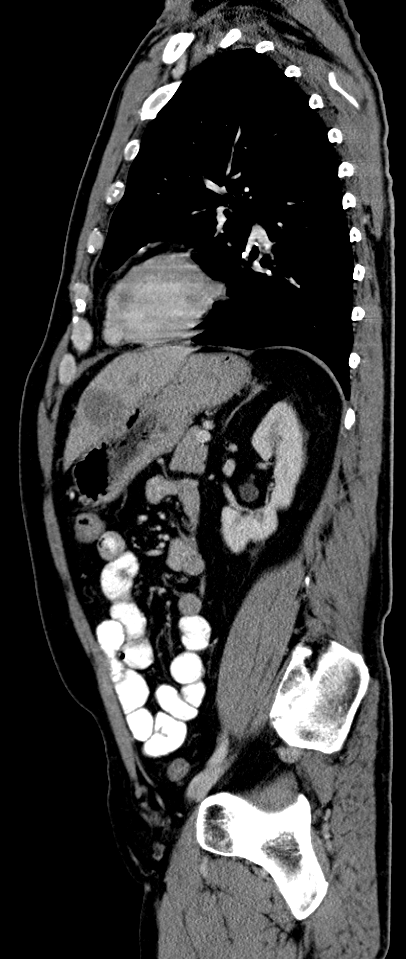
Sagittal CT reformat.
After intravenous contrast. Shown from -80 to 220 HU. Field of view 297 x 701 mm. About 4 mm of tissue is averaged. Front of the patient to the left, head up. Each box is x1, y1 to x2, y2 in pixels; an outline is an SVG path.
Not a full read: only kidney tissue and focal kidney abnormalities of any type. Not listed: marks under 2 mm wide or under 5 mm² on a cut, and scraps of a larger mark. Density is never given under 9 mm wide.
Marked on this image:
The left renal parenchyma is at x1=219 y1=399 x2=306 y2=555.